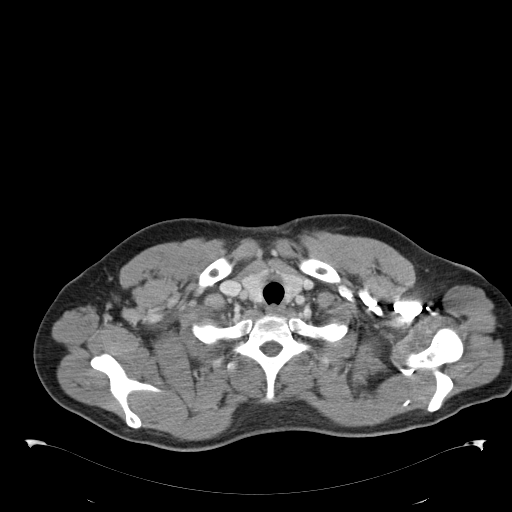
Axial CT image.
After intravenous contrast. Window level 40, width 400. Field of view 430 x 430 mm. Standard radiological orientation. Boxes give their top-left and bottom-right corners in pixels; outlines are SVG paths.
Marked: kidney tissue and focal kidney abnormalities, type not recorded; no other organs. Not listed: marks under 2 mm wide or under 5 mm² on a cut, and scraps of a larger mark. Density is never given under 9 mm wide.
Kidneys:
No kidney is on this slice, which lies roughly 26 cm above the level of the kidneys.